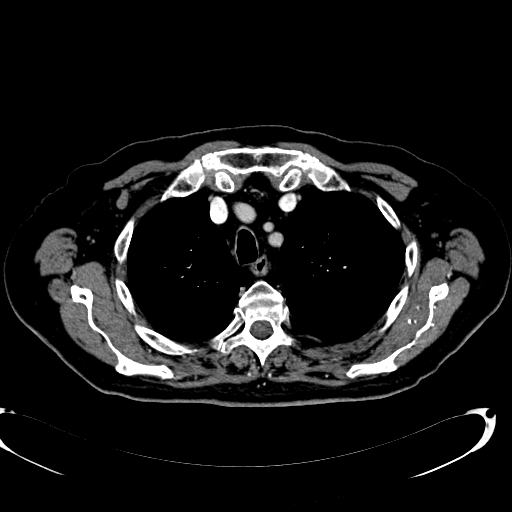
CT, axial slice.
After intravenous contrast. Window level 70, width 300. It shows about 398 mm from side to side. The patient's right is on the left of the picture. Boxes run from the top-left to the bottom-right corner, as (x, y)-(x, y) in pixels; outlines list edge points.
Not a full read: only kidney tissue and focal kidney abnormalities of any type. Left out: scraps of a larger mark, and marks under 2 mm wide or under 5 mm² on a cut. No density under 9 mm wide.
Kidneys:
No kidney is on this slice, which lies roughly 21 cm above the level of the kidneys.